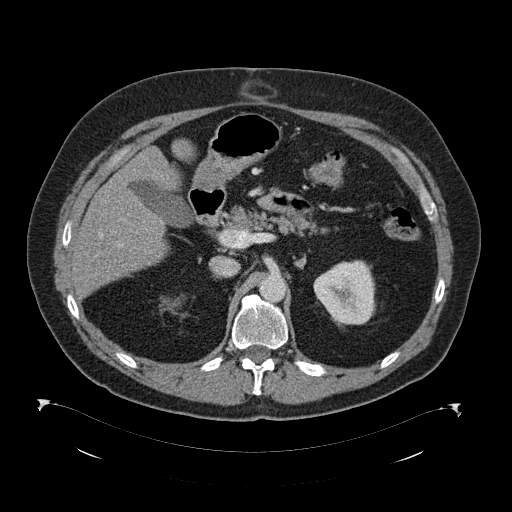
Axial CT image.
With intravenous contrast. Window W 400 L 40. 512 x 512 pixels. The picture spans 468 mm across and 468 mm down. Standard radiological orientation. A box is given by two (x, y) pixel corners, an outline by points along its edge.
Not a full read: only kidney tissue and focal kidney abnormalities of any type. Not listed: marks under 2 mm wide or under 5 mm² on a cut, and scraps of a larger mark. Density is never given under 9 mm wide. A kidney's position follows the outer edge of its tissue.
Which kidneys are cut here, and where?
This cut lies at the very end of the right kidney. Left kidney tissue: outline (354, 260) (367, 264) (371, 270) (373, 278) (375, 304) (373, 307) (372, 317) (363, 325) (351, 325) (335, 321) (327, 312) (325, 306) (316, 297) (313, 287) (315, 279) (330, 269) (333, 265) (339, 262) (351, 262); the slice crosses its upper third.
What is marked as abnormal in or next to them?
No focal abnormality is marked in the left kidney on this image.